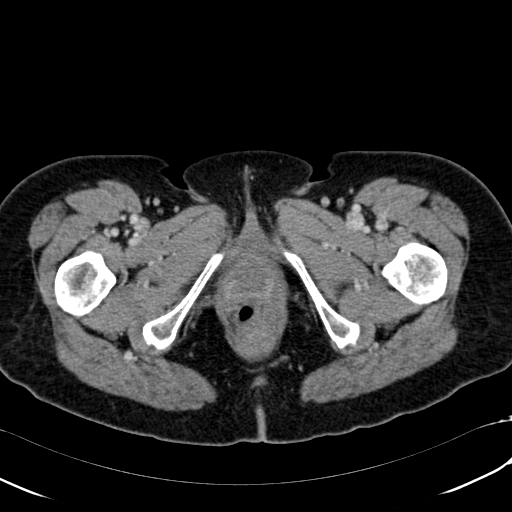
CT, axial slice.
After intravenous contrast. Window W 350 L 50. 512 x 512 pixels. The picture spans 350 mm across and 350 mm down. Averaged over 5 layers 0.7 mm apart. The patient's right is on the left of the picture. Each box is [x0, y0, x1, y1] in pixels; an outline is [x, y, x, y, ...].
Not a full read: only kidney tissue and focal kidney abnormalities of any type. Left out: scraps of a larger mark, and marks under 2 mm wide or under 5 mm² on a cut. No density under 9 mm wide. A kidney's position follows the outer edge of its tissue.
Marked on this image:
This slice is roughly 20 cm below the level of the kidneys and shows no kidney.